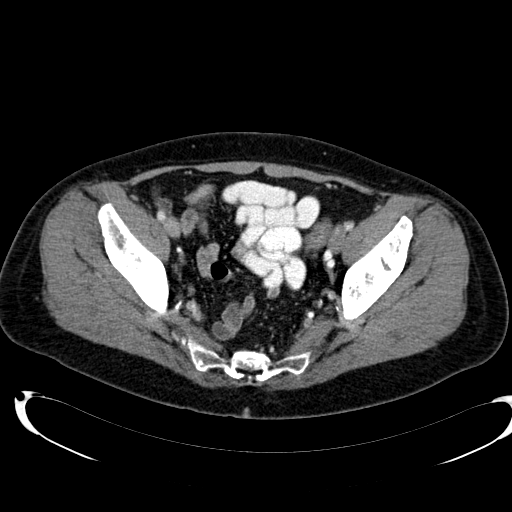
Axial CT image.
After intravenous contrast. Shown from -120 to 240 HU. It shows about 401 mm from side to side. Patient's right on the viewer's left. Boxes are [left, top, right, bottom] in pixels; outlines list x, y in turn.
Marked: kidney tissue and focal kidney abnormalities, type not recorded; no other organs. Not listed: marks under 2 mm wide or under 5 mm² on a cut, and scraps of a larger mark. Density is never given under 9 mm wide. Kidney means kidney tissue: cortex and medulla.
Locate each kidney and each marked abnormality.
No kidney is on this slice, which lies roughly 9 cm below the level of the kidneys.